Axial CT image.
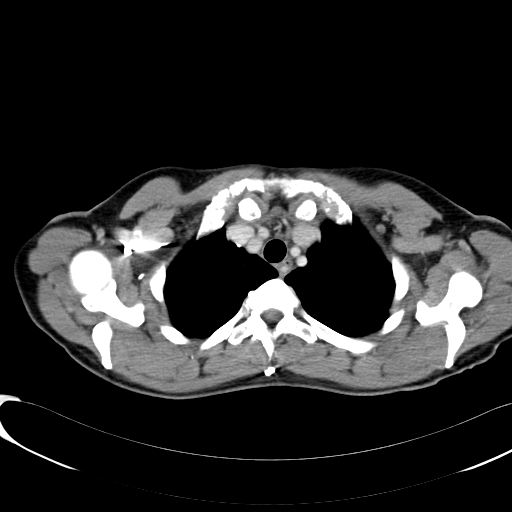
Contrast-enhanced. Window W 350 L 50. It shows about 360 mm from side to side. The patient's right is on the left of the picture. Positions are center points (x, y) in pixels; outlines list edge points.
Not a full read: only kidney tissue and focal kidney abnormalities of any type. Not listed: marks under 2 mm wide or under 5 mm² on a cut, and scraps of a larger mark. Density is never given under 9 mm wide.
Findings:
This slice is roughly 22 cm above the level of the kidneys and shows no kidney.